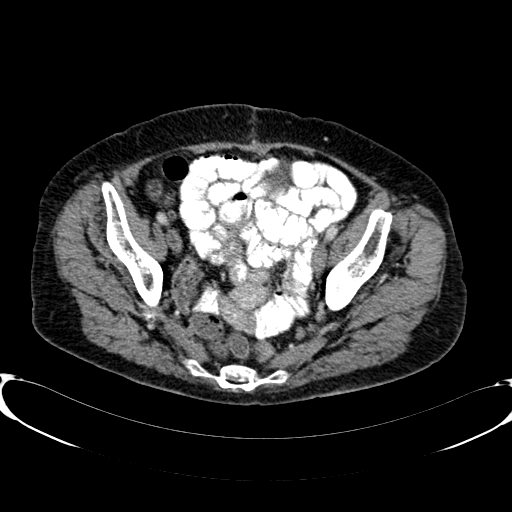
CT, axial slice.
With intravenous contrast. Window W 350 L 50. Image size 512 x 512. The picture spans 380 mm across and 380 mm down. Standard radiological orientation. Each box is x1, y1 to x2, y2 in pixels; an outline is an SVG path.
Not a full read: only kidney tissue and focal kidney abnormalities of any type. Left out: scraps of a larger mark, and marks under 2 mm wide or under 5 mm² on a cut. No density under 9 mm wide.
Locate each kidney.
The slice lies below the level of the kidney, by roughly 8 cm; no kidney tissue is cut.
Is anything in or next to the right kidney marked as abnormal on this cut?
No.
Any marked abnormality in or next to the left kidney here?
No.